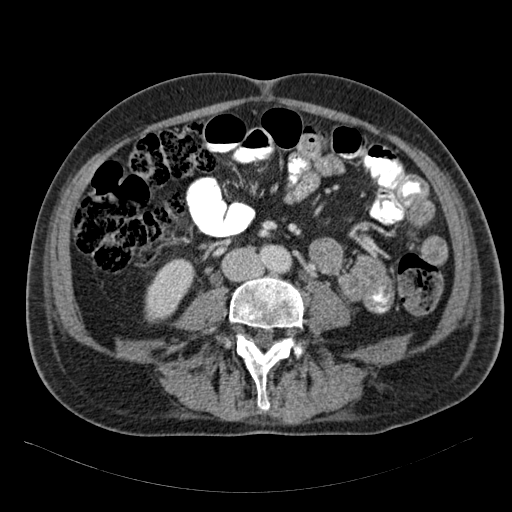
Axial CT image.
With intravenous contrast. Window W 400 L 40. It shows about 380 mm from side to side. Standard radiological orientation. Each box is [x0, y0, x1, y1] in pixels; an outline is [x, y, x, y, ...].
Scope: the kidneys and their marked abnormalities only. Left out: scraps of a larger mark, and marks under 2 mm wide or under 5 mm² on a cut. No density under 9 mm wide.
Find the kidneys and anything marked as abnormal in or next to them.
The right renal parenchyma is at [146, 258, 195, 322], cut through its lower pole. The left kidney is not seen on this cut.
No focal abnormality is marked in the right kidney on this image.